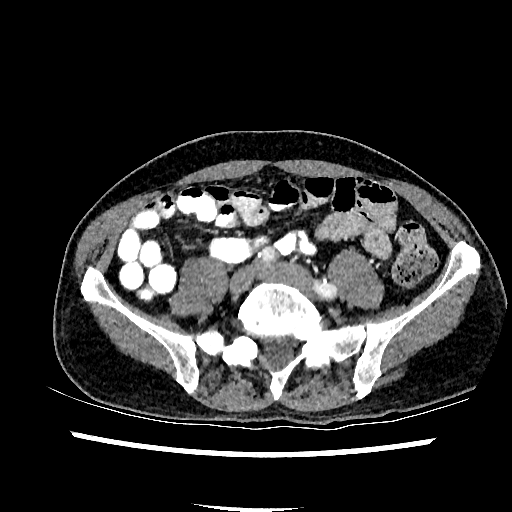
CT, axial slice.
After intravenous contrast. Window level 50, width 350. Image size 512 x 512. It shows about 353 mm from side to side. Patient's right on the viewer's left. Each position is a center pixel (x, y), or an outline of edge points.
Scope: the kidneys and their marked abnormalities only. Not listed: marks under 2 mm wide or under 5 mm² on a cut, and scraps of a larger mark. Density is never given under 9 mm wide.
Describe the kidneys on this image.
This slice is about 7 cm below the level of the kidneys and shows no kidney.